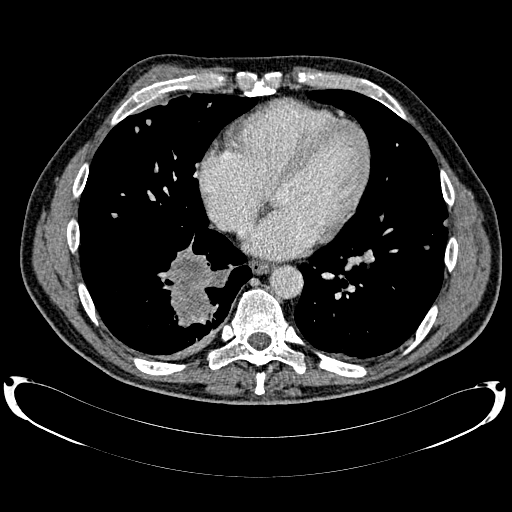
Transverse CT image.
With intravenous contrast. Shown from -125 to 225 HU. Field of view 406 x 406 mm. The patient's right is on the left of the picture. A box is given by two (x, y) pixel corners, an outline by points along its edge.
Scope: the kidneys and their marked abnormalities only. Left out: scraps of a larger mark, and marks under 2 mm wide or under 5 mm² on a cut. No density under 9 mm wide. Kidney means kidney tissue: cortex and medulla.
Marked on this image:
This slice is roughly 10 cm above the level of the kidneys and shows no kidney.